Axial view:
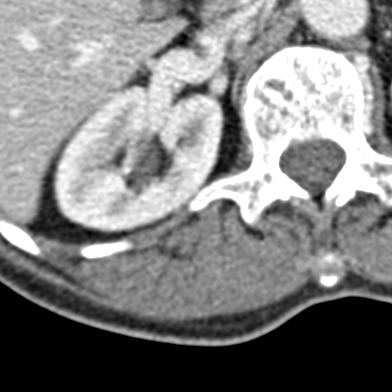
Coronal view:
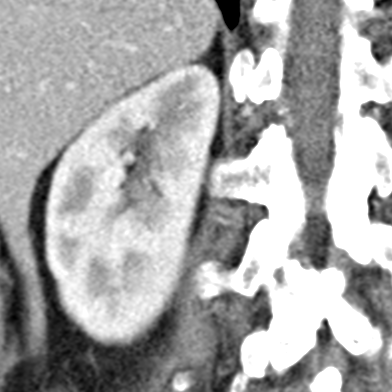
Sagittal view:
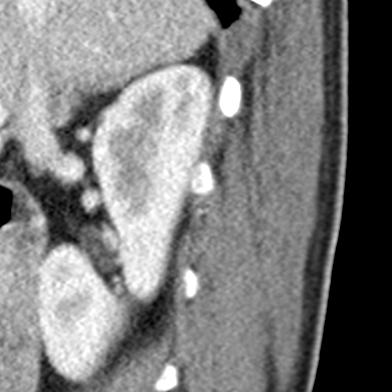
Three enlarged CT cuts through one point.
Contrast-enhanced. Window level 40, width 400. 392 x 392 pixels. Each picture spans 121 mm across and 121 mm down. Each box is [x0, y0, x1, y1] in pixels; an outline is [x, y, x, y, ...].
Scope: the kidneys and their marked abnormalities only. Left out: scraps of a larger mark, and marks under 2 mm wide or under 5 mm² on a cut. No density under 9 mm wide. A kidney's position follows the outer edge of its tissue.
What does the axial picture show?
Right kidney tissue: outline [128, 91, 136, 91, 147, 96, 147, 132, 145, 138, 129, 149, 117, 163, 125, 172, 128, 182, 140, 187, 157, 178, 165, 171, 170, 161, 170, 153, 156, 137, 155, 126, 165, 123, 164, 115, 168, 110, 193, 95, 207, 96, 220, 104, 223, 112, 223, 122, 218, 153, 204, 182, 185, 203, 171, 214, 159, 220, 124, 231, 99, 231, 86, 225, 80, 225, 70, 218, 59, 200, 56, 191, 56, 177, 66, 150, 84, 124, 103, 105, 117, 95].
No focal abnormality is marked in the right kidney on this image.
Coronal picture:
Right kidney tissue: outline [185, 65, 202, 65, 206, 67, 216, 81, 217, 115, 204, 168, 194, 198, 179, 272, 171, 292, 157, 314, 134, 340, 127, 342, 104, 342, 88, 332, 79, 323, 63, 299, 55, 275, 48, 264, 45, 247, 45, 226, 54, 175, 78, 137, 101, 116, 126, 96].
No focal abnormality is marked in the right kidney on this image.
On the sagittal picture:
Right kidney tissue: in two parts, outline [63, 247, 74, 248, 88, 260, 107, 295, 124, 299, 124, 309, 117, 334, 110, 341, 92, 368, 77, 380, 66, 376, 52, 360, 45, 347, 40, 327, 39, 290, 41, 268, 49, 257] and outline [173, 65, 193, 66, 212, 85, 213, 93, 205, 137, 182, 195, 160, 279, 150, 295, 135, 296, 129, 291, 120, 247, 108, 206, 99, 188, 92, 157, 92, 142, 105, 115, 128, 87, 161, 68].
No focal lesion is recorded in the right kidney on this cut.